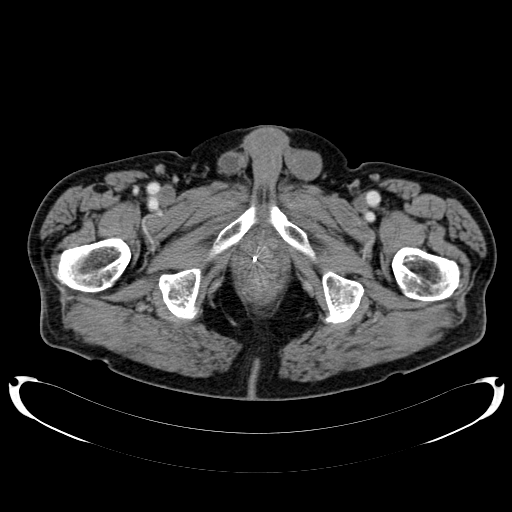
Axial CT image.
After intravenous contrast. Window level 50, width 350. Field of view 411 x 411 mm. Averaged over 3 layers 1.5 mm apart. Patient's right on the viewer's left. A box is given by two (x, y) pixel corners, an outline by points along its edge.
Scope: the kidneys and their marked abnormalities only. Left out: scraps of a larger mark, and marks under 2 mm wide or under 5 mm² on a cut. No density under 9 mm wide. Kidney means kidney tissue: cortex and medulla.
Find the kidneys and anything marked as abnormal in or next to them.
This slice is roughly 20 cm below the level of the kidneys and shows no kidney.